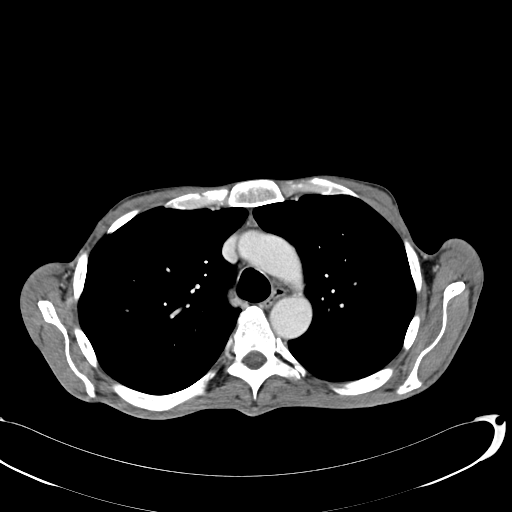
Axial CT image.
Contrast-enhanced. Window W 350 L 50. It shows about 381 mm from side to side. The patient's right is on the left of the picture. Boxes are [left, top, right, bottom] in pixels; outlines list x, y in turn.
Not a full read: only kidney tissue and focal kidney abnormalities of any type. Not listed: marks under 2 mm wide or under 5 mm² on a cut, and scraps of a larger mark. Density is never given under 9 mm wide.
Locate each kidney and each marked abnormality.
The slice lies above the level of the kidney, by about 24 cm; no kidney tissue is cut.